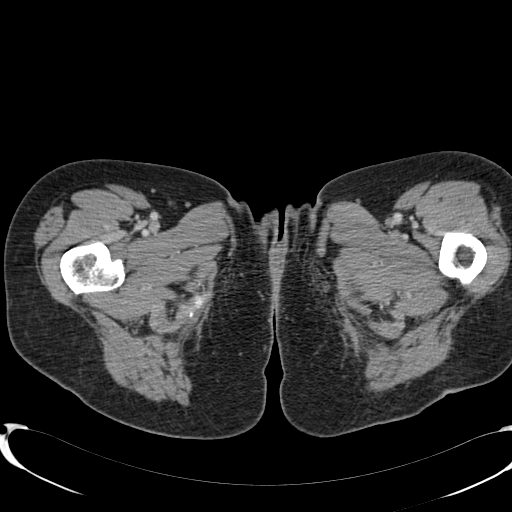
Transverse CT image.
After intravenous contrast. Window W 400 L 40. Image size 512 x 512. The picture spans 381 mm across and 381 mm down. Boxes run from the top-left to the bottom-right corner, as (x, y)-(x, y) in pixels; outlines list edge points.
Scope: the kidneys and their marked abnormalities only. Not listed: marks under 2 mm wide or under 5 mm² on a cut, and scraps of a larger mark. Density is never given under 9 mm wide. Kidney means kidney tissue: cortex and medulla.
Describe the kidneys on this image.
The slice lies below the level of the kidneys, by roughly 23 cm; no kidney tissue is cut.